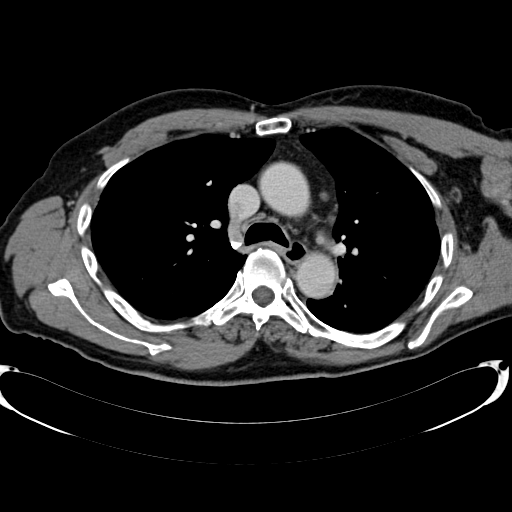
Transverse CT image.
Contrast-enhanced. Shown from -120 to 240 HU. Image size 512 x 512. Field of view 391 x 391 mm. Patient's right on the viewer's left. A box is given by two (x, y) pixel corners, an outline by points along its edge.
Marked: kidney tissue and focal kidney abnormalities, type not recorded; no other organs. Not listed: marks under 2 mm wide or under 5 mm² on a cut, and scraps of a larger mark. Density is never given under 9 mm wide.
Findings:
The slice lies above the level of the kidneys, by roughly 19 cm; no kidney tissue is cut.